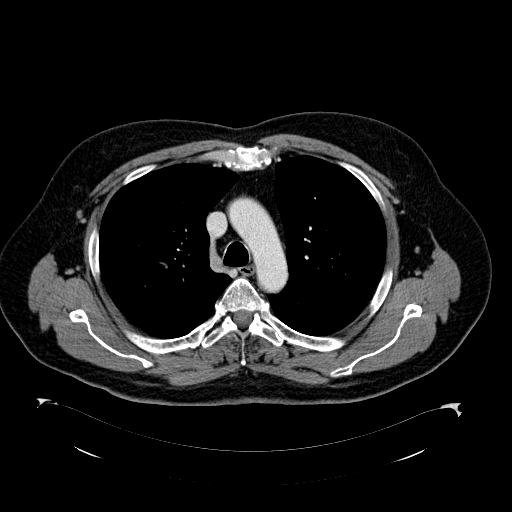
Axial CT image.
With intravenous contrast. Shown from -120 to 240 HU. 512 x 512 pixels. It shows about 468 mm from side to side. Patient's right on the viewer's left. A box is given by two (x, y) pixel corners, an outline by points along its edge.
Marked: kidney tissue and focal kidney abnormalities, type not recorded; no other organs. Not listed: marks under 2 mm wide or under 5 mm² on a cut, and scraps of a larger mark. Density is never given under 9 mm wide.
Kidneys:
No kidney is on this slice, which lies about 19 cm above the level of the kidneys.